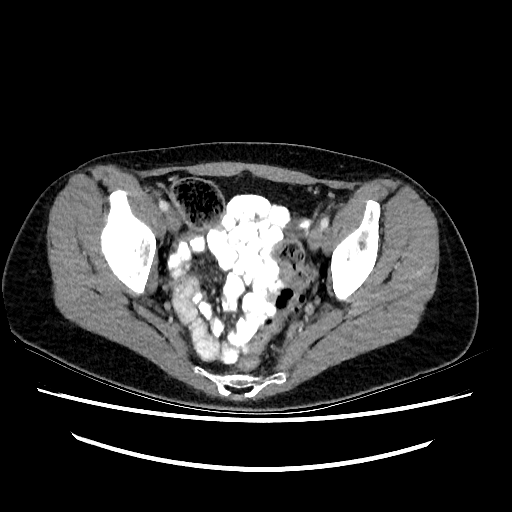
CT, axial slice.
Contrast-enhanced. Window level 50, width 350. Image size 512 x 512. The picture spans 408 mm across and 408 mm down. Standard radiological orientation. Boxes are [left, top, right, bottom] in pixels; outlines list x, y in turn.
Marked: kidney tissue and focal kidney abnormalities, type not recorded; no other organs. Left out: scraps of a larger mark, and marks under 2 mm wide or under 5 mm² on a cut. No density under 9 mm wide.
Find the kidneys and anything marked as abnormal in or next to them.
No kidney is on this slice, which lies about 15 cm below the level of the kidneys.